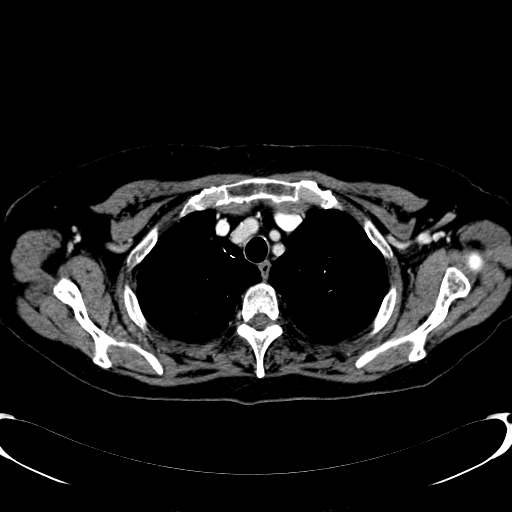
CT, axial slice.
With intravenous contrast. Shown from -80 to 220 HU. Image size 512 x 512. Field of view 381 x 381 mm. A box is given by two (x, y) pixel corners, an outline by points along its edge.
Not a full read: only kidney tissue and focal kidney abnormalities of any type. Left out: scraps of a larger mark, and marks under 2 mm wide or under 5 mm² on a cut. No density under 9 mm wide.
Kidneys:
No kidney is on this slice, which lies about 23 cm above the level of the kidney.